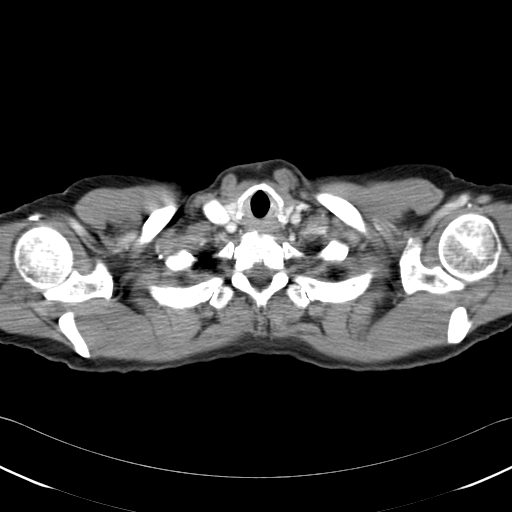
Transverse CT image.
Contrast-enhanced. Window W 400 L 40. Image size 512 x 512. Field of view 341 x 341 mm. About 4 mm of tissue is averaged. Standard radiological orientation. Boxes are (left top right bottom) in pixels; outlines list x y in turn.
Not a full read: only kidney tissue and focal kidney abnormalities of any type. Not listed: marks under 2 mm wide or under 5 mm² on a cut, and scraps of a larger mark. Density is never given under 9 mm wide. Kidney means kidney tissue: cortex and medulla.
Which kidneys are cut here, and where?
The slice lies above the level of the kidneys, by about 23 cm; no kidney tissue is cut.
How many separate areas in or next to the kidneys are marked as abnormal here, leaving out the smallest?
None.